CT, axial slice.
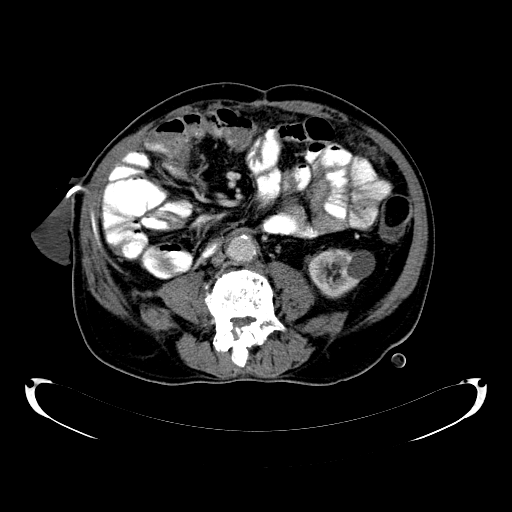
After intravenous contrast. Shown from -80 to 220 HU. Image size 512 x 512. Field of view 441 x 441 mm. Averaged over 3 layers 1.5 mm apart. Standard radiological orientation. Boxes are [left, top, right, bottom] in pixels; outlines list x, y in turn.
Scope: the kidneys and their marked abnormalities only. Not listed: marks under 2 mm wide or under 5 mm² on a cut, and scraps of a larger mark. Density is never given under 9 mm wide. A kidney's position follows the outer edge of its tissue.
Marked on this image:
The right kidney is not seen on this cut. Left kidney tissue: outline [330, 248, 335, 254, 338, 252, 338, 248, 348, 252, 352, 252, 347, 269, 347, 274, 350, 277, 361, 278, 360, 282, 352, 290, 342, 296, 335, 298, 328, 298, 324, 296, 316, 288, 309, 272, 309, 266, 313, 258, 319, 252]; the slice crosses its lower third.
Abnormality of the left kidney, medial part, 16 x 7 mm, at [302, 254, 314, 275].
The left kidney has an abnormality of 6 x 5 mm, anterior part, at [330, 247, 339, 255].
28 x 24 mm abnormality of the left kidney, lateral part, outline [366, 250, 371, 252, 376, 260, 374, 271, 371, 275, 366, 278, 349, 277, 347, 275, 347, 268, 351, 258, 351, 254]; attenuation near 15 HU, close to water in density, hypodense to the adjacent parenchyma (85 HU).